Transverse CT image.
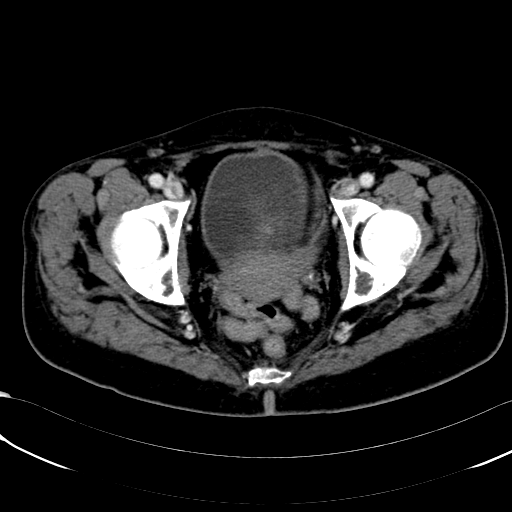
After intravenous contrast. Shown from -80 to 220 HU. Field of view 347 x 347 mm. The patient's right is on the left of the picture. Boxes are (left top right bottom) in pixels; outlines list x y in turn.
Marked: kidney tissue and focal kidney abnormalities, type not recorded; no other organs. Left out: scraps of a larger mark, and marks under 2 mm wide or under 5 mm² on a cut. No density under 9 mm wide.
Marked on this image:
This slice is about 13 cm below the level of the kidneys and shows no kidney.